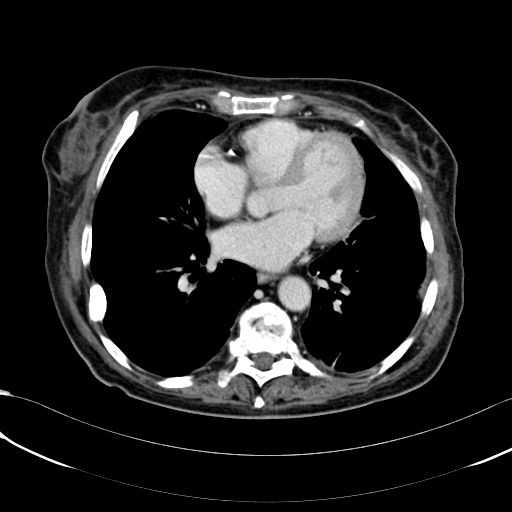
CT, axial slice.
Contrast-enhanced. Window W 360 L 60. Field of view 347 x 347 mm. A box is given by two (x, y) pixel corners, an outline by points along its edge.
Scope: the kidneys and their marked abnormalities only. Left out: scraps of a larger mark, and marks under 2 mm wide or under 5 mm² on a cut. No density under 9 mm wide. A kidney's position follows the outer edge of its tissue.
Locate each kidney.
This slice is about 7 cm above the level of the kidneys and shows no kidney.
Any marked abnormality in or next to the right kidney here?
No.
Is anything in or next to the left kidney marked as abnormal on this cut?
No.